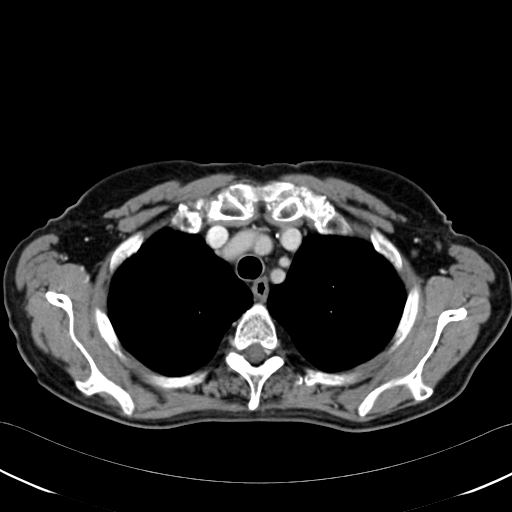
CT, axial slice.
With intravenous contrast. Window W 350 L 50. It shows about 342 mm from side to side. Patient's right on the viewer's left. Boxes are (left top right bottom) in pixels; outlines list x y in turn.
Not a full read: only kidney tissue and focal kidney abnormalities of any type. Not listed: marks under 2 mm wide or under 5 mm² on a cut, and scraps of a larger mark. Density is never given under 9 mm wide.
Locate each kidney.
The slice lies above the level of the kidneys, by about 22 cm; no kidney tissue is cut.
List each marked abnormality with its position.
None.